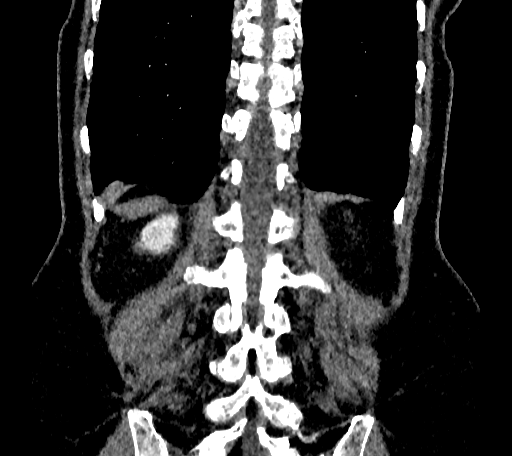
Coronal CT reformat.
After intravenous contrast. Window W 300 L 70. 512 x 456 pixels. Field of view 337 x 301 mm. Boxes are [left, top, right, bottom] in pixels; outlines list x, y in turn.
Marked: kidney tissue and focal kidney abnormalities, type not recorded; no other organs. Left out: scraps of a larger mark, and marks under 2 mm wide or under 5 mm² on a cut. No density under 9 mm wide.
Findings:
Right kidney [135, 210, 181, 256]. The left kidney is not seen on this cut.
No lesion is recorded in the right kidney on this cut.